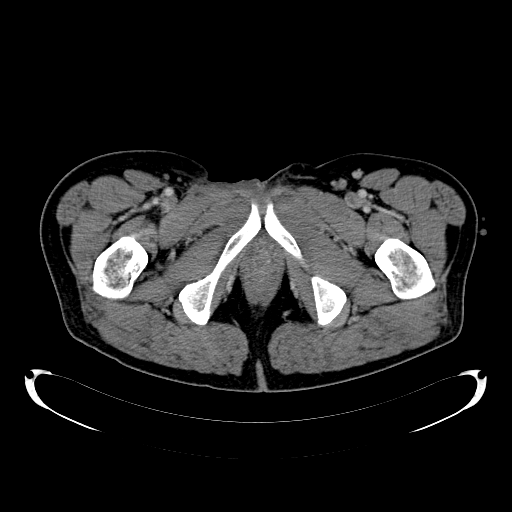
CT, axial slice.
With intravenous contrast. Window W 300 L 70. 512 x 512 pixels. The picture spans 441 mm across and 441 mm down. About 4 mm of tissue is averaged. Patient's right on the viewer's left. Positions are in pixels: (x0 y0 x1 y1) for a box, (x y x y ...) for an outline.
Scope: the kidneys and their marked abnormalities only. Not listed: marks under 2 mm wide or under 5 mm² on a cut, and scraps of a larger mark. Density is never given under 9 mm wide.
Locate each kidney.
No kidney is on this slice, which lies about 20 cm below the level of the kidneys.
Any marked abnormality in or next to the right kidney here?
No.
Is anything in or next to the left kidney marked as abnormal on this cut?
No.